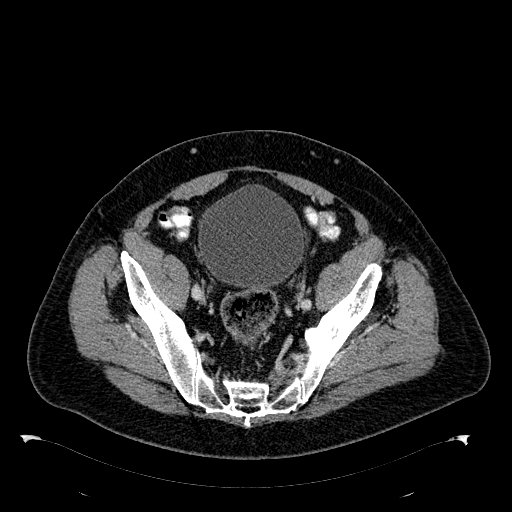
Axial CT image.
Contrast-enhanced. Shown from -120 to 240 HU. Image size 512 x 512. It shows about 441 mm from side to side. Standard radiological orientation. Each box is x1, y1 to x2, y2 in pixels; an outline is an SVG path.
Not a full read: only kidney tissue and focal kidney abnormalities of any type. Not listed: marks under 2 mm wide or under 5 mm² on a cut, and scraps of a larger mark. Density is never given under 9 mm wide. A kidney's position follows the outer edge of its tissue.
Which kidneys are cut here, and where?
This slice is about 13 cm below the level of the kidneys and shows no kidney.
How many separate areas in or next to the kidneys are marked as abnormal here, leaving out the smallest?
None.